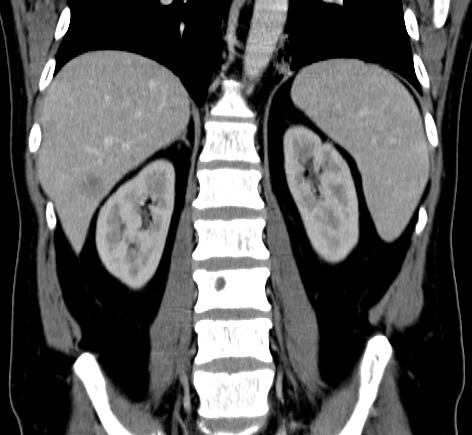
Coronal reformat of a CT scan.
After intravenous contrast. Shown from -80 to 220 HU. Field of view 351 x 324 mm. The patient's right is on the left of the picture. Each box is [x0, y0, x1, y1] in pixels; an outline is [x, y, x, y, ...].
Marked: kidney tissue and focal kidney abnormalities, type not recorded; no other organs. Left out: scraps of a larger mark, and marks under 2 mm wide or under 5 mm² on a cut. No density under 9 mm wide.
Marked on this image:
Right kidney tissue: outline [161, 159, 169, 161, 172, 164, 175, 171, 174, 210, 170, 219, 165, 248, 156, 270, 151, 279, 144, 287, 134, 290, 111, 274, 102, 262, 96, 247, 95, 229, 99, 214, 103, 206, 120, 186, 131, 178, 135, 177, 145, 166, 151, 162]. Left kidney tissue: outline [293, 125, 302, 125, 310, 129, 320, 137, 322, 141, 332, 145, 340, 153, 350, 169, 358, 198, 359, 240, 355, 248, 341, 262, 329, 263, 316, 252, 308, 237, 296, 203, 289, 190, 285, 173, 284, 136, 287, 129].
No abnormality is recorded in either kidney on this cut.